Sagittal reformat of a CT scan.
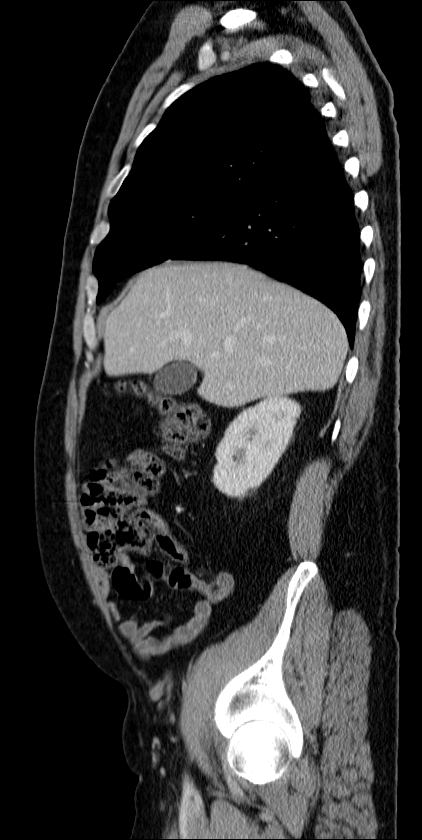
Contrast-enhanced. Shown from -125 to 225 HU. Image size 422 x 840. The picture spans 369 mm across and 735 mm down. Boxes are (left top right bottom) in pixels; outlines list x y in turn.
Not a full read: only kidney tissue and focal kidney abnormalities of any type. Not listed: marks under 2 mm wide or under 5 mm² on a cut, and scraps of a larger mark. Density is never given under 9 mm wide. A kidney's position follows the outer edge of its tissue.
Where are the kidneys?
The right renal parenchyma is at (212 396 302 498).
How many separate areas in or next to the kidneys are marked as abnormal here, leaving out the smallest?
None to list on this cut.